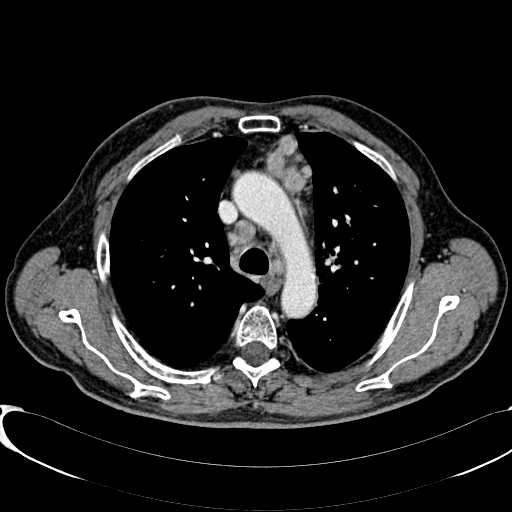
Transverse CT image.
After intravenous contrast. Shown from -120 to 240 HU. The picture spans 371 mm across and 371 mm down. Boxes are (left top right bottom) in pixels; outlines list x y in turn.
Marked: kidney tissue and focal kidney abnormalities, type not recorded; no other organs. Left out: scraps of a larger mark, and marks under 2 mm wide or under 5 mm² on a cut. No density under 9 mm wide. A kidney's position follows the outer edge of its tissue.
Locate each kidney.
This slice is about 18 cm above the level of the kidneys and shows no kidney.
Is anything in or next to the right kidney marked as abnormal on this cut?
No.
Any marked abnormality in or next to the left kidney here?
No.